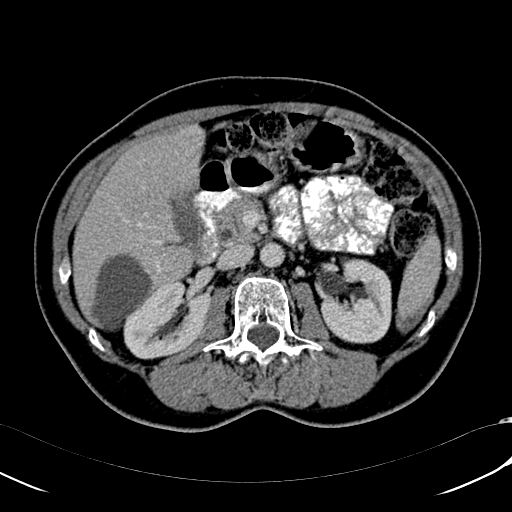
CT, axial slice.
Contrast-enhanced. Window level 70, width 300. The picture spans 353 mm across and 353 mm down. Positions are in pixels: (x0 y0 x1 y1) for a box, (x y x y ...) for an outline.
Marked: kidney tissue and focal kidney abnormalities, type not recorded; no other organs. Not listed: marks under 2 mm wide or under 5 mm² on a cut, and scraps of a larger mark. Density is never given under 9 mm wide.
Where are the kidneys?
Right kidney tissue: outline (171 283 182 284 185 288 185 292 179 307 176 308 179 313 173 316 168 322 159 328 159 339 162 339 164 333 173 332 178 326 182 324 184 321 184 317 188 314 190 310 191 301 193 299 204 294 208 294 210 296 210 302 201 330 196 338 188 346 175 353 172 353 168 356 159 356 156 358 139 358 128 348 126 343 126 323 133 313 145 304 164 286). Left kidney tissue: outline (349 260 364 261 375 265 385 273 391 285 390 324 387 332 381 338 373 342 357 343 343 340 337 336 328 326 321 312 322 303 332 301 342 309 352 312 354 310 353 305 356 301 359 299 365 300 369 297 370 294 361 282 349 279 345 275 344 262), cut through its interpolar region.
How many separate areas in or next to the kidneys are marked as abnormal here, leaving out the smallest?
None.
No lesion is recorded in either kidney on this cut.